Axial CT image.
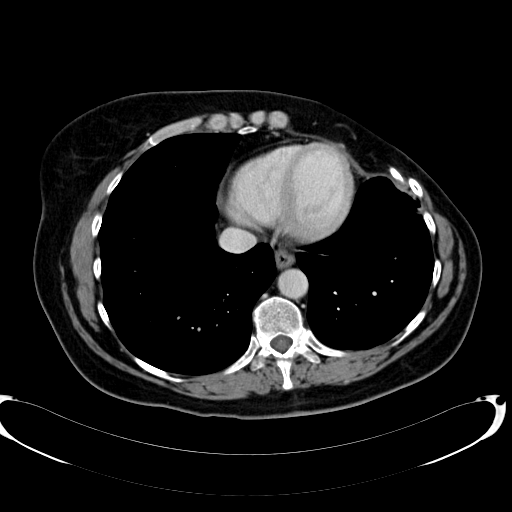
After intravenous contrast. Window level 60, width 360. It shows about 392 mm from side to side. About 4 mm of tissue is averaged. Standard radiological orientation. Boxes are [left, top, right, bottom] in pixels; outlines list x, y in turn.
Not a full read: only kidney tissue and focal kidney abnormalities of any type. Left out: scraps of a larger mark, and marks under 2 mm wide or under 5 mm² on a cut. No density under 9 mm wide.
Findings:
The slice lies above the level of the kidneys, by about 6 cm; no kidney tissue is cut.